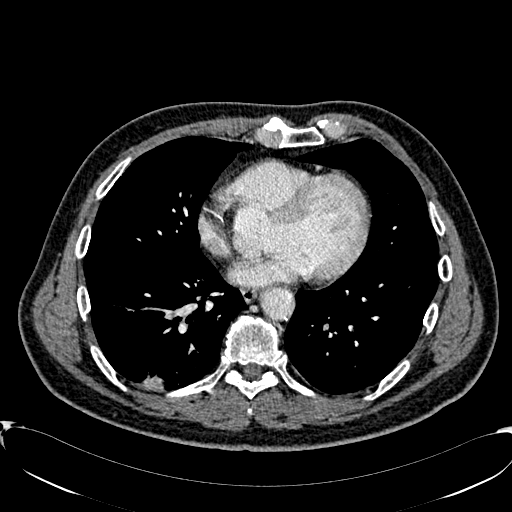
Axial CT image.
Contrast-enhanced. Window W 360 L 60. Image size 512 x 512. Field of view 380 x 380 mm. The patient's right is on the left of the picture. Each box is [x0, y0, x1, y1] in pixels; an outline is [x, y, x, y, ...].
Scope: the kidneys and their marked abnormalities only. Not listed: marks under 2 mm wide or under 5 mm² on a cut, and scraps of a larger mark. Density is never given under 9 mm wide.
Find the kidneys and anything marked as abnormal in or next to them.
The slice lies above the level of the kidney, by about 10 cm; no kidney tissue is cut.